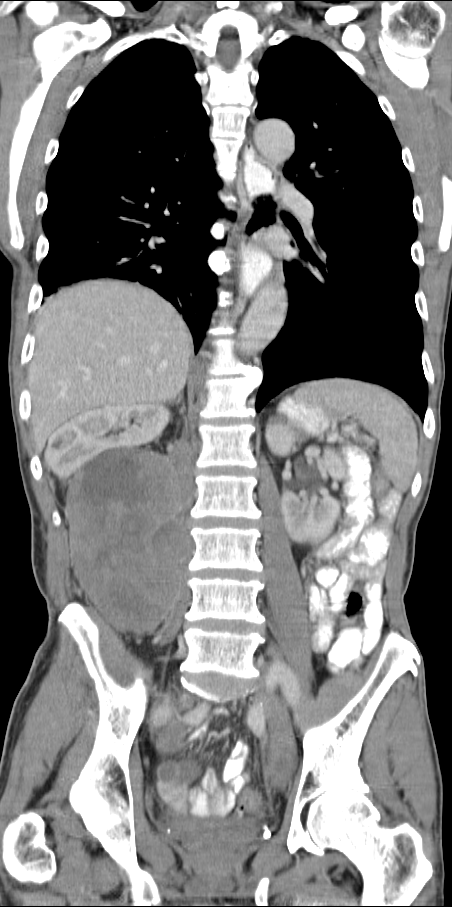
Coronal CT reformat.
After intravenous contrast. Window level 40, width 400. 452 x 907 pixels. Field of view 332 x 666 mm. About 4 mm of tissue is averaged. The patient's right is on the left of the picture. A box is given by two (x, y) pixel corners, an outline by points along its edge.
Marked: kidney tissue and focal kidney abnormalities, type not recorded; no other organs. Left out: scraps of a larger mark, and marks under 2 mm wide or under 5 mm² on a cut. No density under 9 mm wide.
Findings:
The right renal parenchyma is at (43, 400)-(171, 480). Left kidney tissue: in three parts, outline (270, 423) (279, 423) (290, 428) (295, 432) (295, 447) (291, 453) (285, 455) (278, 455) (273, 453) (273, 451) (269, 447) (266, 437) (266, 429), outline (288, 492) (295, 492) (301, 497) (303, 501) (308, 504) (317, 503) (323, 500) (334, 500) (338, 502) (340, 507) (337, 518) (325, 535) (317, 539) (311, 539) (307, 541) (297, 541) (290, 537) (289, 531) (285, 524) (282, 508) (282, 497) (285, 493) and outline (327, 449) (336, 451) (340, 454) (343, 464) (346, 466) (344, 477) (340, 479) (335, 479) (330, 476) (327, 469) (323, 464) (323, 453).
0.8 x 0.6 cm lesion of the right kidney, lateral part, at (51, 437)-(64, 450).
The left kidney shows no marked lesion here.